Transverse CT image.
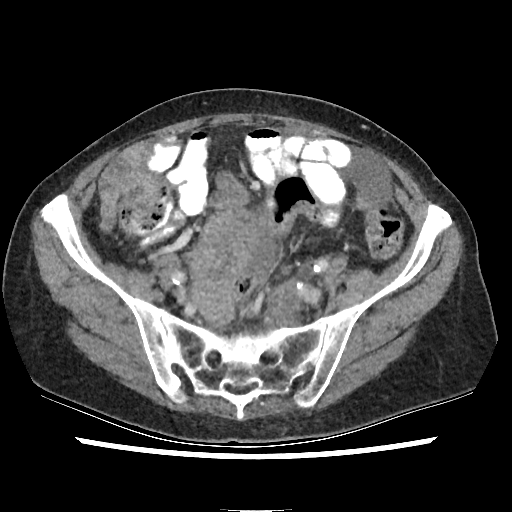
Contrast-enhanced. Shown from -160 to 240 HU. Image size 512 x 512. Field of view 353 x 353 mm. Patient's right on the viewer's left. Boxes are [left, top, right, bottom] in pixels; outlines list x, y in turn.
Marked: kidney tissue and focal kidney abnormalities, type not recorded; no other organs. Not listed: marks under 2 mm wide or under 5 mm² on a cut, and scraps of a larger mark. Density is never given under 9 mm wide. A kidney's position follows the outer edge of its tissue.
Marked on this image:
No kidney is on this slice, which lies roughly 7 cm below the level of the kidneys.